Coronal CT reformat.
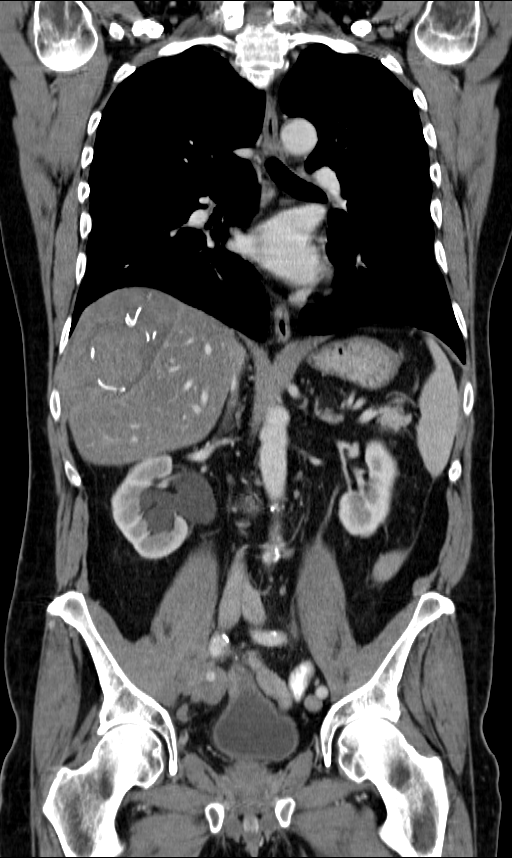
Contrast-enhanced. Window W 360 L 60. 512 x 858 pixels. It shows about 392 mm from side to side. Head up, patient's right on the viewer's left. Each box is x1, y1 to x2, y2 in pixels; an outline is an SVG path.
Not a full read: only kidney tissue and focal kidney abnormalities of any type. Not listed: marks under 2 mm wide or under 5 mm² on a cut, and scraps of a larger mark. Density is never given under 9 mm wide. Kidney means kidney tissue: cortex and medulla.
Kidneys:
The right renal parenchyma is at x1=110 y1=453 x2=190 y2=562. Left kidney x1=337 y1=439 x2=399 y2=540.
No focal abnormality is marked in the right kidney on this image.